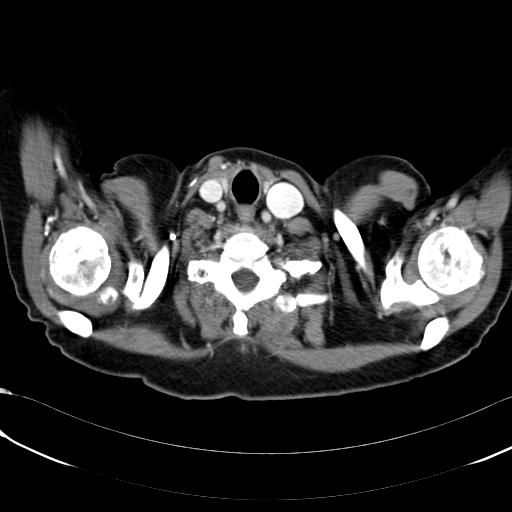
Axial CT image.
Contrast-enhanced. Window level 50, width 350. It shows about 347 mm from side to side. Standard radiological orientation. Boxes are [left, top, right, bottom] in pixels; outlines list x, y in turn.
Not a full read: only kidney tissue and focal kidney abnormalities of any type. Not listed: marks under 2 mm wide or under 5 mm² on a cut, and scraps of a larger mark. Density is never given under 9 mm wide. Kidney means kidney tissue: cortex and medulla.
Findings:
This slice is about 23 cm above the level of the kidneys and shows no kidney.